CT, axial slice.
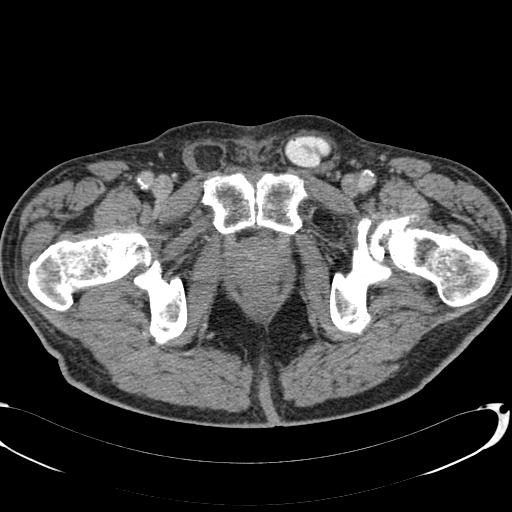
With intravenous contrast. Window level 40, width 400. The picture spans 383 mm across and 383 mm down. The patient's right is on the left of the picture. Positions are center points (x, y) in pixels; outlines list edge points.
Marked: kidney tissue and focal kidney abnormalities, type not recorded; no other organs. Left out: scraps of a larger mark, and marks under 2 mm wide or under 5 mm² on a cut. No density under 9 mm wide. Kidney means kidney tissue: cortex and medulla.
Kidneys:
This slice is about 13 cm below the level of the kidneys and shows no kidney.